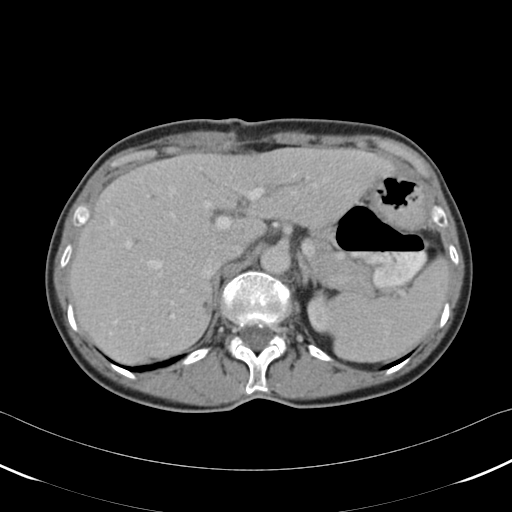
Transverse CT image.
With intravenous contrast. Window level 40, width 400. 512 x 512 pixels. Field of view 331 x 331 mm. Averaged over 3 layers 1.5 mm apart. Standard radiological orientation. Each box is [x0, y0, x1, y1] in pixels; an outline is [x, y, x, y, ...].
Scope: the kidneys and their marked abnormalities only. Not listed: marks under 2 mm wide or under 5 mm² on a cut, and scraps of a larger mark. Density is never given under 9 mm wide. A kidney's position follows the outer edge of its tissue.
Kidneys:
The right kidney is not seen on this cut. Left kidney tissue: outline [317, 296, 324, 296, 326, 298, 327, 302, 329, 327, 325, 330, 317, 330, 312, 325, 311, 321, 309, 319, 308, 305, 310, 303, 311, 299]; the slice crosses its upper pole.
No focal abnormality is marked in the left kidney on this image.